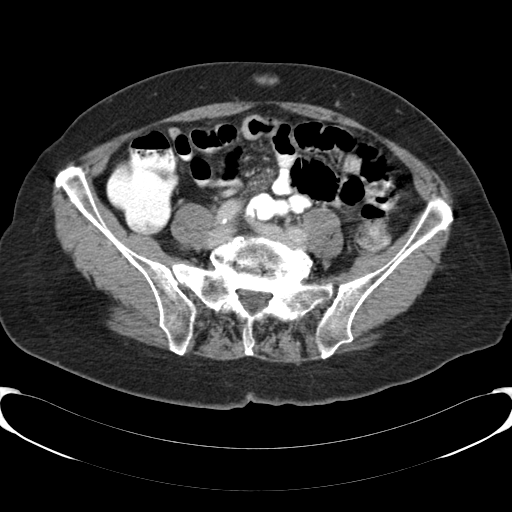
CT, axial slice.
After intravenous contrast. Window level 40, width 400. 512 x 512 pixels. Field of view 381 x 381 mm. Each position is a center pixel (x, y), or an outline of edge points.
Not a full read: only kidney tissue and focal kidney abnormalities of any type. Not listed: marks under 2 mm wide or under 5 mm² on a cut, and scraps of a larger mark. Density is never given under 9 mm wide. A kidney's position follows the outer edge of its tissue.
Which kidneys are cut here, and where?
This slice is roughly 3 cm below the level of the kidneys and shows no kidney.
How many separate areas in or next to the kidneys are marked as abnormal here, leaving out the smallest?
None.